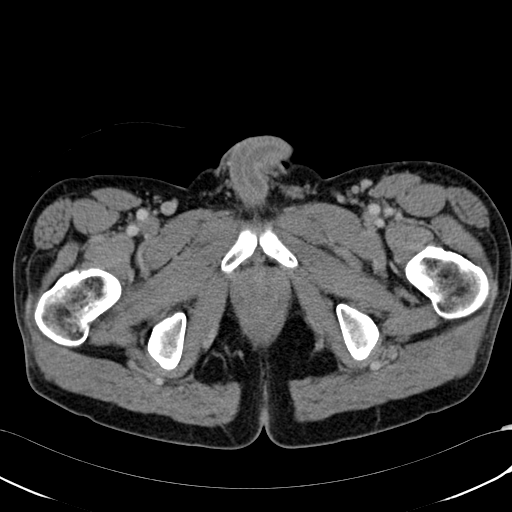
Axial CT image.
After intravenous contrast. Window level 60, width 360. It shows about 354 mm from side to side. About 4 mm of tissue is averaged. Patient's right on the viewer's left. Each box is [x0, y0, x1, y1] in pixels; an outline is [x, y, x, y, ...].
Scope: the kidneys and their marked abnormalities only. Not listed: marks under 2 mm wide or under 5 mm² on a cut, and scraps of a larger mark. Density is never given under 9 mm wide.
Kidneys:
The slice lies below the level of the kidneys, by about 21 cm; no kidney tissue is cut.